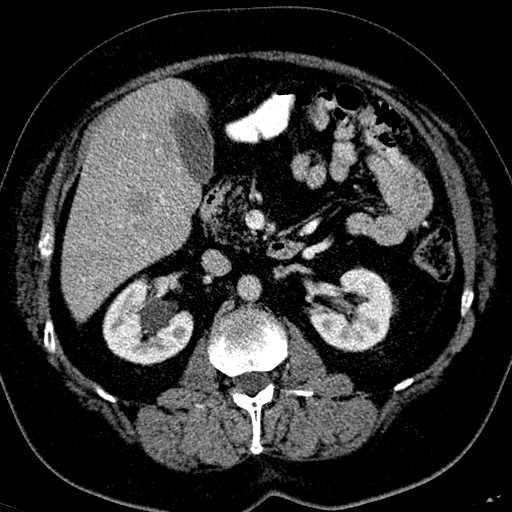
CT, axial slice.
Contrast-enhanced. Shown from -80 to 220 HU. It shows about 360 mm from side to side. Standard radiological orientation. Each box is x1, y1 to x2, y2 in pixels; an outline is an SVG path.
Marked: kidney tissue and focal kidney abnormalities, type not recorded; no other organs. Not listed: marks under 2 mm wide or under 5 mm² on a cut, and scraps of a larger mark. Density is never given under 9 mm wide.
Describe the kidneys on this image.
Right kidney tissue: outline M139 279L148 280L149 284V289L146 293L144 303L135 311L141 317V339L143 341H147L149 338L153 337L158 331L165 329L174 319L176 314L181 313L182 311H186L192 317L193 321L192 336L189 339L188 343L185 345V347L174 356L169 357L164 361H160L159 363L142 364L137 363L136 361L125 360L124 358L119 357L111 350L104 337L105 314L110 308L112 302L117 298L118 294L122 290L127 288L129 284Z, cut through its interpolar region. Left kidney tissue: outline M353 269H367L371 272L378 274L390 287L391 298L393 299V314L391 315L390 326L388 327L387 334L380 343L376 344L374 347L369 348L368 350L363 351L343 350L342 348H338L333 346L332 344L327 343L320 336L319 332L311 323V314L323 313L324 311L327 313L341 314L345 319L350 321V323L351 321L357 318V309L358 306L364 301L363 297L356 293L347 292L344 289L343 285L341 284L340 280L341 274Z; the slice crosses its interpolar region.
No focal lesion is recorded in either kidney on this cut.